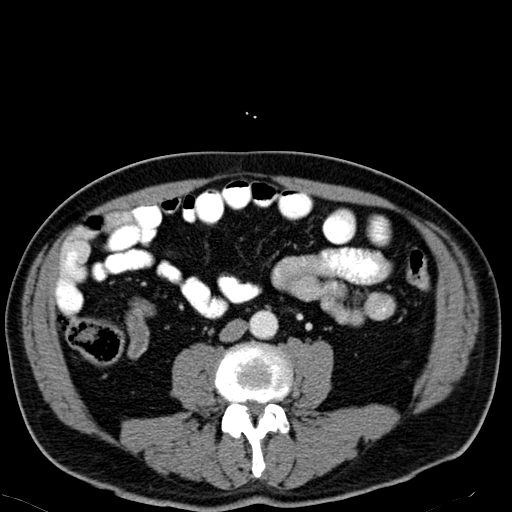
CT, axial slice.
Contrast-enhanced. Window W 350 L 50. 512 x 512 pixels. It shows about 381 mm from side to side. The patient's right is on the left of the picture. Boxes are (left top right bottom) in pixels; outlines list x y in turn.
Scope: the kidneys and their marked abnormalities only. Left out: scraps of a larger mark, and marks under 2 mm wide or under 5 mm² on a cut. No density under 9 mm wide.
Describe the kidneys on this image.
This slice is roughly 3 cm below the level of the kidneys and shows no kidney.